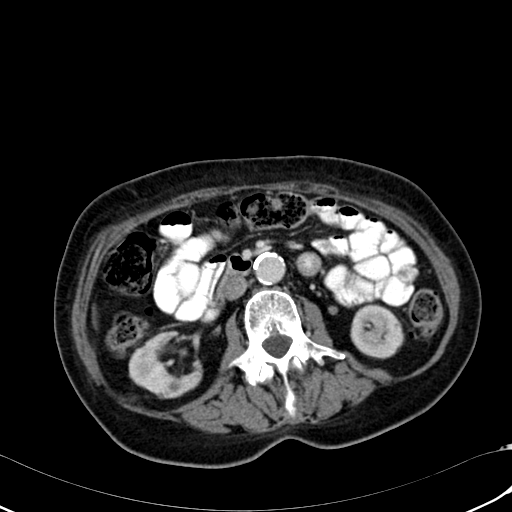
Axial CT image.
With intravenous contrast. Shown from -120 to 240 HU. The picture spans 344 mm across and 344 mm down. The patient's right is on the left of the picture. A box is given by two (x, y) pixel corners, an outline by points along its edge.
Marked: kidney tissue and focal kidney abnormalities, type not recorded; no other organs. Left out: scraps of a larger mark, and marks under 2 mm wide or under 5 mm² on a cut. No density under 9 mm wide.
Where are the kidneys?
Right kidney (127, 329)-(204, 401). The left renal parenchyma is at (349, 303)-(405, 361), at the level of its lower third.
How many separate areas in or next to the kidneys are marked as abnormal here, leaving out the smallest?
Two.
Right renal focal lesion, at (157, 392)-(165, 398); under 5 mm on this cut.
Focal lesion of the right kidney, posteromedial part, 6 x 5 mm, at (169, 381)-(180, 392).